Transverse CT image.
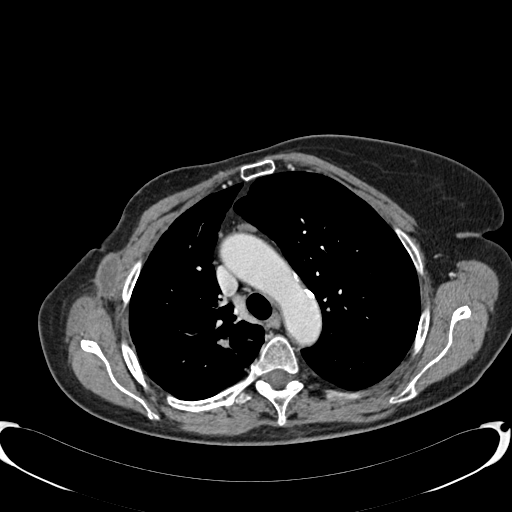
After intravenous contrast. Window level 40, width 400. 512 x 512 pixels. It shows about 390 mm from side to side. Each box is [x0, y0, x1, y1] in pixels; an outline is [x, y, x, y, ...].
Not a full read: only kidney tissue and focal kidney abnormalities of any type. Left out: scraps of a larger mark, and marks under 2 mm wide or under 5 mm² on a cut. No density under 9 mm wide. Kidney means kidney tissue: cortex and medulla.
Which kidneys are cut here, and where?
The slice lies above the level of the kidney, by roughly 19 cm; no kidney tissue is cut.
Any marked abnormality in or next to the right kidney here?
No.
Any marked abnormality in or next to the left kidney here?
No.